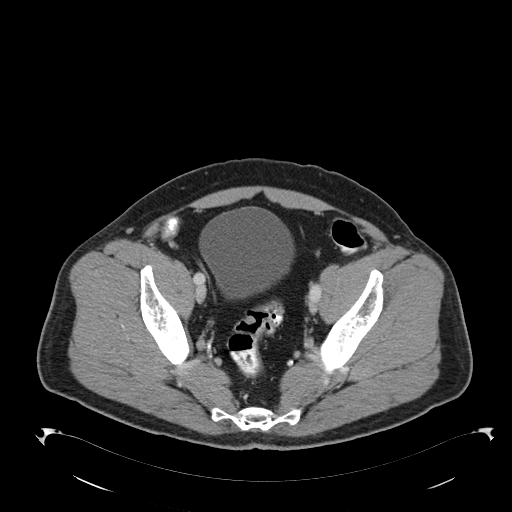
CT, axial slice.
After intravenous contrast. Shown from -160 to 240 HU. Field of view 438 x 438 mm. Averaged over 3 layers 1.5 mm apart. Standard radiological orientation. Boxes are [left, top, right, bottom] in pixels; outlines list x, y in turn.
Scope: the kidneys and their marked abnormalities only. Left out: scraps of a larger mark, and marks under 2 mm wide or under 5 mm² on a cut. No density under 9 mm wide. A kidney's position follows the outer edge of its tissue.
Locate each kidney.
No kidney is on this slice, which lies roughly 11 cm below the level of the kidneys.
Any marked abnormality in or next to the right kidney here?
No.
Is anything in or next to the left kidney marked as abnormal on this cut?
No.